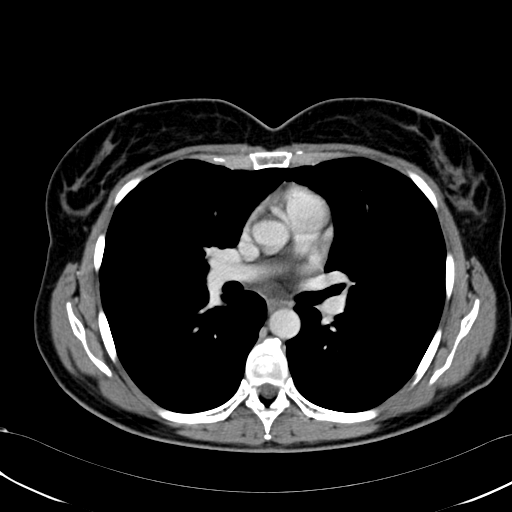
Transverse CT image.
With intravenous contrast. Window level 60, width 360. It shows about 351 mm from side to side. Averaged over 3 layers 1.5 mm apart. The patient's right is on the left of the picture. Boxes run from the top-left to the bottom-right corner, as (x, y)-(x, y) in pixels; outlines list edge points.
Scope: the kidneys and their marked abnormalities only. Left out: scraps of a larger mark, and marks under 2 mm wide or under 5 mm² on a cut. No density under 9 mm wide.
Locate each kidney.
The slice lies above the level of the kidneys, by roughly 12 cm; no kidney tissue is cut.
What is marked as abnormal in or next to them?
None.